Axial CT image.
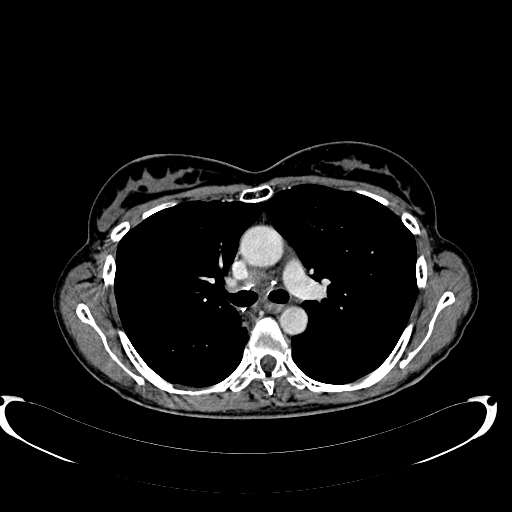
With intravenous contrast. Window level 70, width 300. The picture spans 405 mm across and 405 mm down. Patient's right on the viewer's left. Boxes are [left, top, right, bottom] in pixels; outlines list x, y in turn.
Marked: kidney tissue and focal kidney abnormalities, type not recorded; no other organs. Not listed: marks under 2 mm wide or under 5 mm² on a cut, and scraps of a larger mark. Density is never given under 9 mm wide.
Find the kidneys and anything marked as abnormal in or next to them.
This slice is about 17 cm above the level of the kidney and shows no kidney.